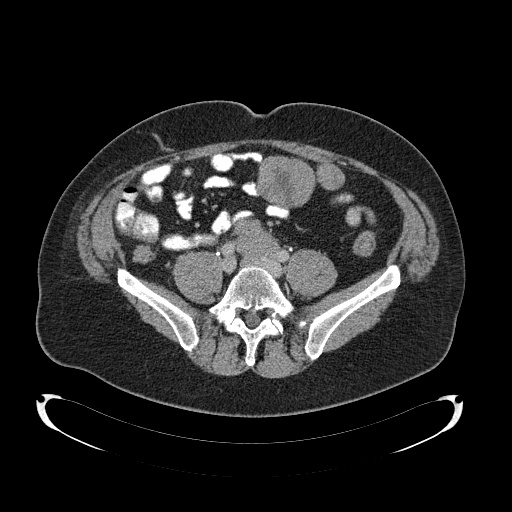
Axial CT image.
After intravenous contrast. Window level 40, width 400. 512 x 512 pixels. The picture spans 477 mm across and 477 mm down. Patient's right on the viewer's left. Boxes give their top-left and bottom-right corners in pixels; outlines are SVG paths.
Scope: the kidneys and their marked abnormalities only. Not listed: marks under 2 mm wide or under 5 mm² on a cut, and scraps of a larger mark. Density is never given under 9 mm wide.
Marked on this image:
No kidney is on this slice, which lies about 7 cm below the level of the kidneys.